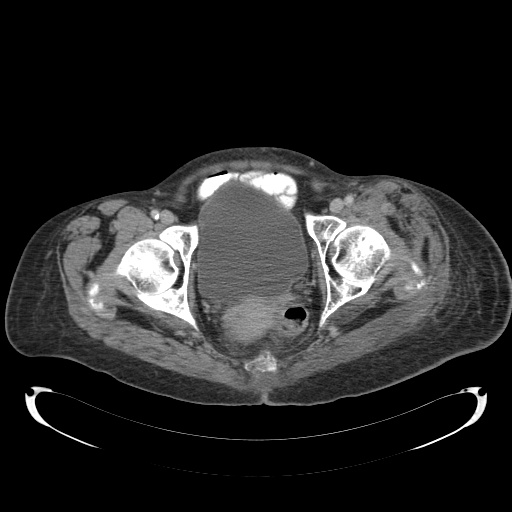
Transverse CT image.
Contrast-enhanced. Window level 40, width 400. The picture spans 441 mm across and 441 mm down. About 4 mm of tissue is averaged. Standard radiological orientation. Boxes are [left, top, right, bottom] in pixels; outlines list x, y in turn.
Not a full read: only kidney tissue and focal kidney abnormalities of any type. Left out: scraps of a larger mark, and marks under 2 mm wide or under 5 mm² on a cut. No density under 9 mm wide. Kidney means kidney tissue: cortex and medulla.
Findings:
This slice is roughly 11 cm below the level of the kidneys and shows no kidney.